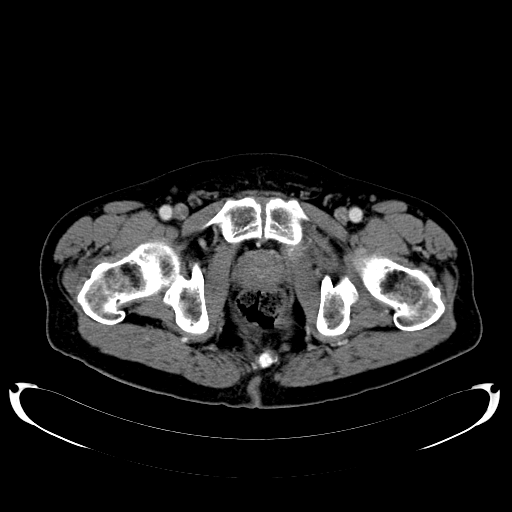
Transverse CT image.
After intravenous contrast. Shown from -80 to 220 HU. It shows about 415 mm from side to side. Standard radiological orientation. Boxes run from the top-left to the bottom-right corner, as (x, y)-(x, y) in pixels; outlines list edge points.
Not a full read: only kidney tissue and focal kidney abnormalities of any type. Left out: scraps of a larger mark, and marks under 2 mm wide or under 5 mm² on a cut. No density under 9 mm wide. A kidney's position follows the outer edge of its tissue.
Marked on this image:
No kidney is on this slice, which lies about 20 cm below the level of the kidneys.